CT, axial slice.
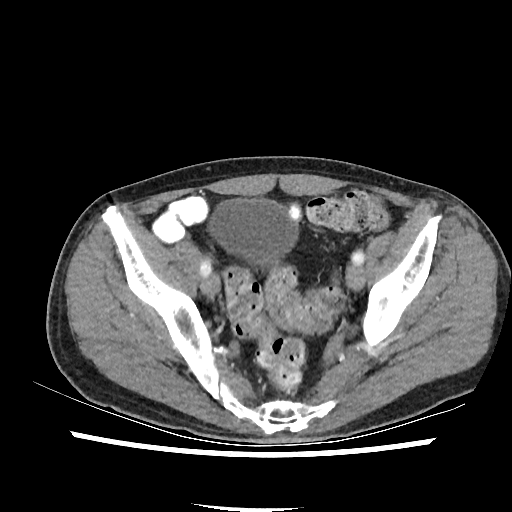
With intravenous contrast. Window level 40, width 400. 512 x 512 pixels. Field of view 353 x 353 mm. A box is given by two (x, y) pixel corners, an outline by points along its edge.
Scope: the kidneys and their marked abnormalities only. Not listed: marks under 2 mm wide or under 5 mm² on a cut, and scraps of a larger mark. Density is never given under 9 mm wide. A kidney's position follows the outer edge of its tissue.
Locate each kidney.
The slice lies below the level of the kidneys, by roughly 13 cm; no kidney tissue is cut.
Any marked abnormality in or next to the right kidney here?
No.
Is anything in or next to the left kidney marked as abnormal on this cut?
No.